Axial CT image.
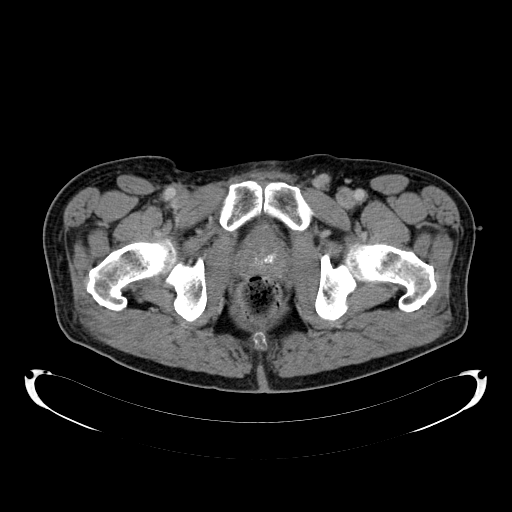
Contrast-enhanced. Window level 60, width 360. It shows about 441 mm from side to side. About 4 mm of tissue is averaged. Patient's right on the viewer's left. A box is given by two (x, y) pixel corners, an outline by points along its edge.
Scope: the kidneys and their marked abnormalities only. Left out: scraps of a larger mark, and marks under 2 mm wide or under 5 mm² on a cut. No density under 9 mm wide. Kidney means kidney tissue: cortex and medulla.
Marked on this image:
This slice is roughly 17 cm below the level of the kidneys and shows no kidney.